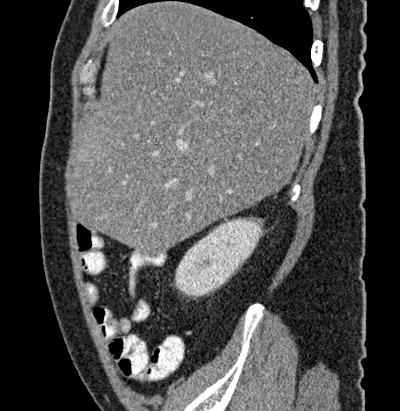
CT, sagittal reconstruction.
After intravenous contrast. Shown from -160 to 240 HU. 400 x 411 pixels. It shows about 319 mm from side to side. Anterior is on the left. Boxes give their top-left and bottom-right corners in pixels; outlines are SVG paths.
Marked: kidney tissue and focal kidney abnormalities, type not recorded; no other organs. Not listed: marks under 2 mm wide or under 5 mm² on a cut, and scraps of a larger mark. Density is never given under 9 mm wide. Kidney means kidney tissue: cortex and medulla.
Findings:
The right renal parenchyma is at x1=174 y1=218 x2=262 y2=297.
No focal abnormality is marked in the right kidney on this image.